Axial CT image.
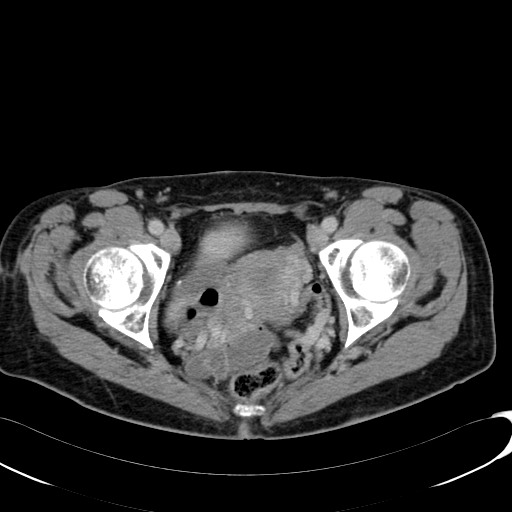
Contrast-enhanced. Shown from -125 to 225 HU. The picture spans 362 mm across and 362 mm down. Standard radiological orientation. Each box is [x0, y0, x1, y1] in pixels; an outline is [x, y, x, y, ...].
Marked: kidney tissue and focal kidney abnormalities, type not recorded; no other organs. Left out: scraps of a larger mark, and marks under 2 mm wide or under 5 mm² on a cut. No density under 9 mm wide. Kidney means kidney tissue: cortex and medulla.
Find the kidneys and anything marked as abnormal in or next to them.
This slice is roughly 18 cm below the level of the kidneys and shows no kidney.